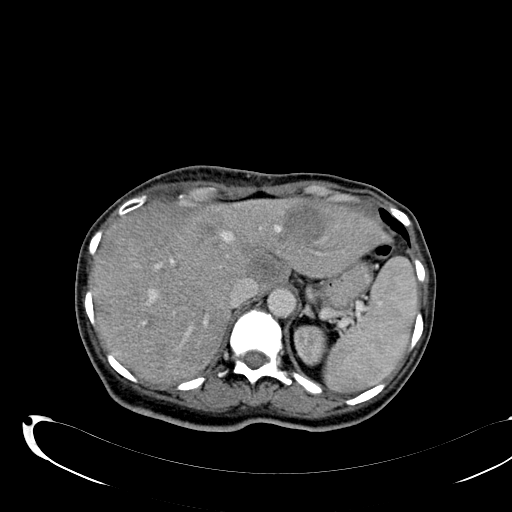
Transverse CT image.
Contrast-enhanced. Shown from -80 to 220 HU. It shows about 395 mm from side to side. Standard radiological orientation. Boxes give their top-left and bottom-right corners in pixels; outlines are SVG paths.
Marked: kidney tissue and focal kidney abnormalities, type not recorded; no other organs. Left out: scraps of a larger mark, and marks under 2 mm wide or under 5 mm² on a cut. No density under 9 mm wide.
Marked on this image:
No right kidney on this image. Left kidney tissue: outline M304 327H319L325 339V348L323 351V356L320 363L317 365L307 364L300 357L295 349L296 340L295 333L297 330Z, at the level of its upper third.
No focal abnormality is marked in the left kidney on this image.